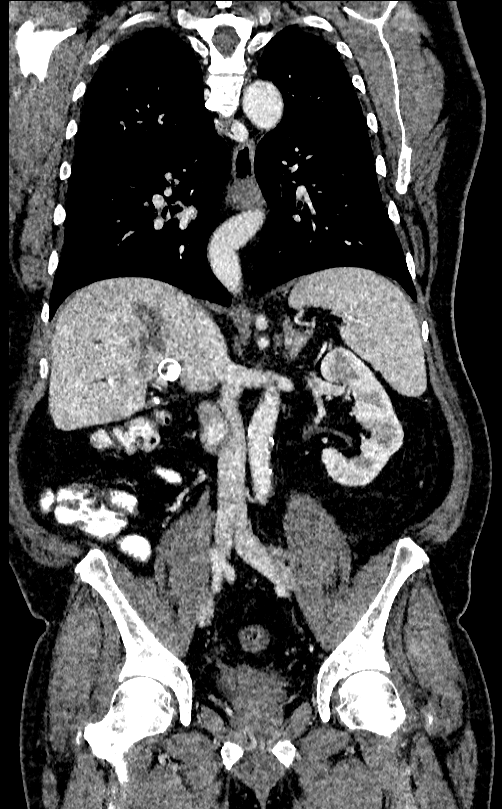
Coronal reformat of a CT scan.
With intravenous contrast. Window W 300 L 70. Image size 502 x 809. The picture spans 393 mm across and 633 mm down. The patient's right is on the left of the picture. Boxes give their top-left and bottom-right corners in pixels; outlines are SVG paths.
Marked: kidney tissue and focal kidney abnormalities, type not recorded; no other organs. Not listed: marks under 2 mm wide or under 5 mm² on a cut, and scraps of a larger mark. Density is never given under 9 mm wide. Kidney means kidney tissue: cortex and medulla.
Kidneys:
The right kidney is absent. Left kidney x1=320 y1=346 x2=405 y2=486.
No abnormality is recorded in the left kidney on this cut.